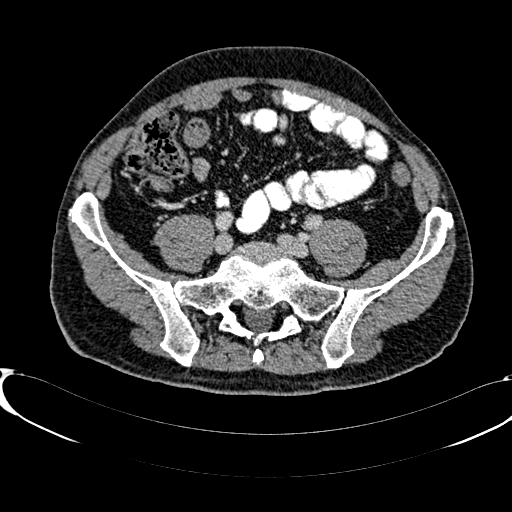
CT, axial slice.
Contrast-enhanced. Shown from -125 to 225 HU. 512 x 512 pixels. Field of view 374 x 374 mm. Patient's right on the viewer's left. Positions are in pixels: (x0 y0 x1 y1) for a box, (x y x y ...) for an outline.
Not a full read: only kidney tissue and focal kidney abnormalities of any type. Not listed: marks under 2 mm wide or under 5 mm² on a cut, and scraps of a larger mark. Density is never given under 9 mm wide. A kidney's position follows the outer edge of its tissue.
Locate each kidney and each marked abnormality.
The slice lies below the level of the kidneys, by about 7 cm; no kidney tissue is cut.